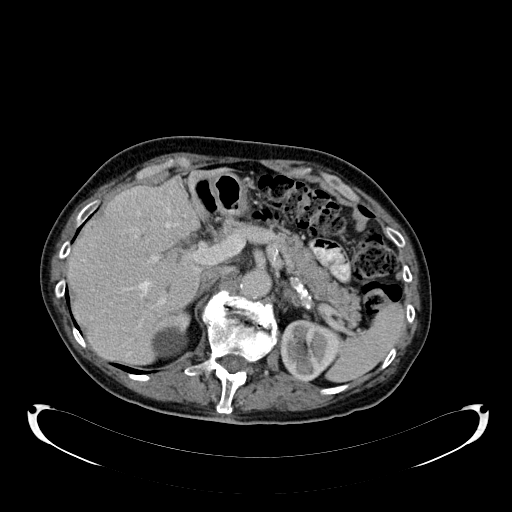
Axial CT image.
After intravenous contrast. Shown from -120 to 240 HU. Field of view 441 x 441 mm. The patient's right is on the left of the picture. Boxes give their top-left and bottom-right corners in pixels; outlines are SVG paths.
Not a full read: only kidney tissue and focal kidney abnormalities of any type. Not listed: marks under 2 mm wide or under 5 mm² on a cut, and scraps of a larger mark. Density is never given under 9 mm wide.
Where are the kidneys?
Right kidney tissue: outline M174 313L176 314H187L188 315V325L185 329V332H181L177 327L173 326L164 328L154 333V329L159 322L163 318Z, at the level of its upper pole. Left kidney tissue: x1=278 y1=318 x2=342 y2=384; the slice crosses its upper pole.
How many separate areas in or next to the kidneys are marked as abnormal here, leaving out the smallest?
One.
- Abnormality of the right kidney, posterior part, 32 x 27 mm, at x1=150 y1=325 x2=189 y2=360; mean about 5 HU, lower than the kidney tissue beside it (about 105 HU).
The left kidney shows no marked abnormality here.